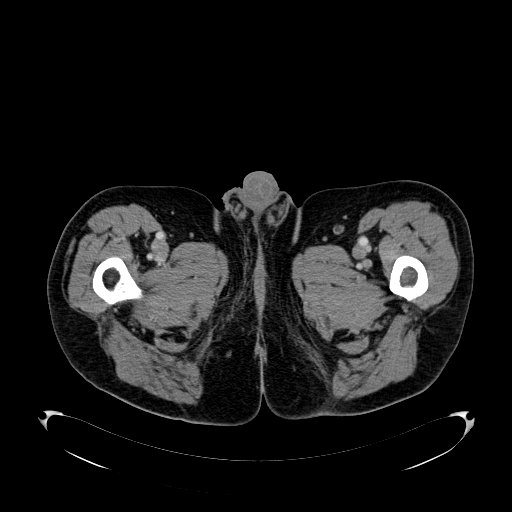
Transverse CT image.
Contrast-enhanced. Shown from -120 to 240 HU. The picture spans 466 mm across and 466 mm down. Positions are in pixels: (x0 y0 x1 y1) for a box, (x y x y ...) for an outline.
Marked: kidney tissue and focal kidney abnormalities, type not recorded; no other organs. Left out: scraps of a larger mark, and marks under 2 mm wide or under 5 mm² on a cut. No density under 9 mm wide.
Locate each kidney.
The slice lies below the level of the kidneys, by roughly 30 cm; no kidney tissue is cut.
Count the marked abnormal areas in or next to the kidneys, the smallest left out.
None.